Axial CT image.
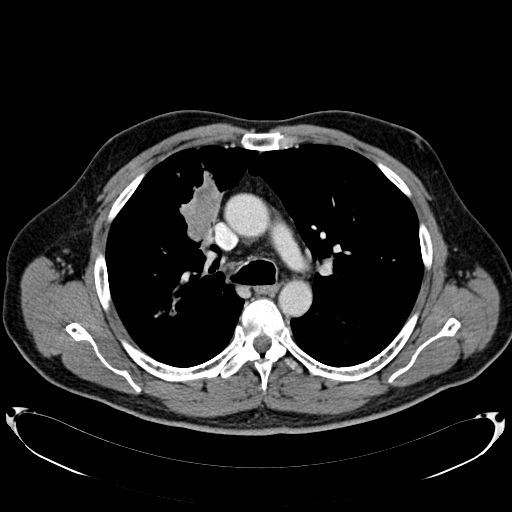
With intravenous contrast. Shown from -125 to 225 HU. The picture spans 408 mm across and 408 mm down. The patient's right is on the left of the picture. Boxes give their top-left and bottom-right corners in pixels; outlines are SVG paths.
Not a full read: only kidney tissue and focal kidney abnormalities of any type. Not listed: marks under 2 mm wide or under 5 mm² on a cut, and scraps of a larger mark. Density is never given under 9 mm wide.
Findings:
The slice lies above the level of the kidneys, by roughly 21 cm; no kidney tissue is cut.